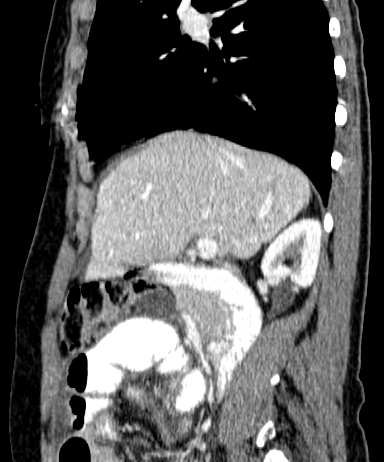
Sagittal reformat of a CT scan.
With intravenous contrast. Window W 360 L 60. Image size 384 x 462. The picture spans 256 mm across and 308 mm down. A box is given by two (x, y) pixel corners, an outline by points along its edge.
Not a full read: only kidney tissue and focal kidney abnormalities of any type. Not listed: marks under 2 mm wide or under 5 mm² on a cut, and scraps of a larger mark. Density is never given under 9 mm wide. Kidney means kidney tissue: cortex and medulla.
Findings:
Right kidney tissue: outline (303, 218) (310, 218) (314, 221) (318, 221) (318, 224) (321, 228) (319, 259) (317, 262) (315, 275) (312, 281) (306, 286) (300, 286) (292, 279) (292, 277) (288, 273) (271, 275) (269, 277) (264, 274) (262, 270) (263, 257) (268, 248) (278, 236) (288, 230) (297, 221).
No focal abnormality is marked in the right kidney on this image.